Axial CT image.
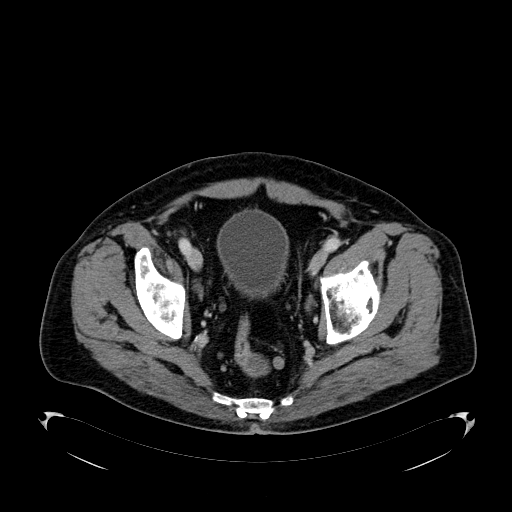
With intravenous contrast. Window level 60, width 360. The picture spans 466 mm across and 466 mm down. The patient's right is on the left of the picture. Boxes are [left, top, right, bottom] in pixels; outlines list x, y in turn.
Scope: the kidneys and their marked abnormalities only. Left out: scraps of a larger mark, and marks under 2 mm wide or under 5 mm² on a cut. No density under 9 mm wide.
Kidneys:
This slice is about 17 cm below the level of the kidneys and shows no kidney.